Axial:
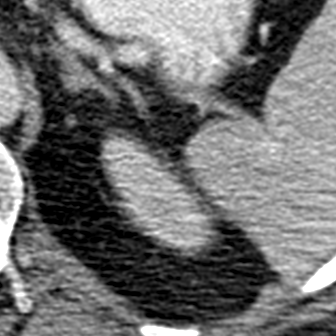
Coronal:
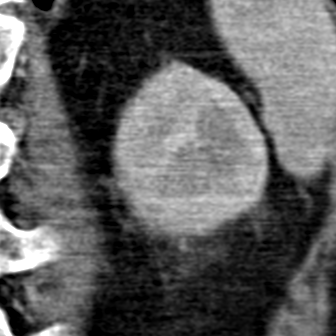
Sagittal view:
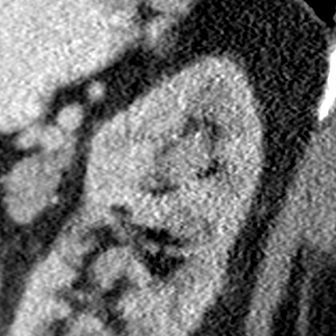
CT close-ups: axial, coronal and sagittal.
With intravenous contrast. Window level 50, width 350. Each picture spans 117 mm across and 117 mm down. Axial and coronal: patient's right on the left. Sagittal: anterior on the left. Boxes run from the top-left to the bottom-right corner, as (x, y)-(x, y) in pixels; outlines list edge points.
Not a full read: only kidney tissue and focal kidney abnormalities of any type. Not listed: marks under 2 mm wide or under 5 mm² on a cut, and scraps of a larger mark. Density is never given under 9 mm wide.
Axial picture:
Left kidney (101, 133)-(213, 254), at the level of its upper pole.
No focal abnormality is marked in the left kidney on this image.
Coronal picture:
The left renal parenchyma is at (114, 61)-(271, 239).
No lesion is recorded in the left kidney on this cut.
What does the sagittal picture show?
Left kidney tissue: in two parts, outline (57, 246) (62, 247) (69, 257) (67, 268) (61, 272) (60, 321) (53, 328) (50, 335) (10, 335) (12, 324) (30, 275) (38, 262) and outline (210, 57) (224, 57) (232, 60) (240, 69) (253, 90) (257, 102) (261, 128) (259, 178) (253, 192) (249, 209) (242, 221) (227, 257) (223, 284) (214, 303) (203, 317) (198, 327) (189, 335) (125, 335) (126, 328) (120, 312) (121, 304) (133, 295) (165, 283) (181, 260) (183, 254) (180, 245) (177, 242) (167, 239) (151, 214) (123, 205) (116, 206) (109, 215) (101, 218) (90, 226) (83, 225) (80, 214) (86, 199) (86, 170) (93, 140) (95, 135) (105, 125) (119, 113) (134, 104) (148, 90) (166, 81) (179, 71) (cut off by the picture's edge).
No focal abnormality is marked in the left kidney on this image.